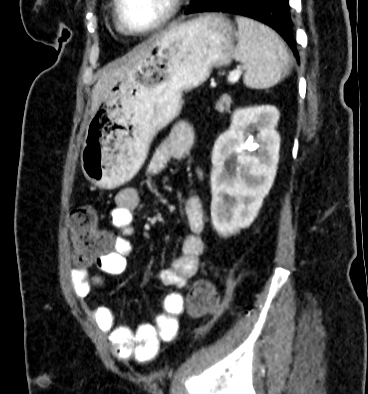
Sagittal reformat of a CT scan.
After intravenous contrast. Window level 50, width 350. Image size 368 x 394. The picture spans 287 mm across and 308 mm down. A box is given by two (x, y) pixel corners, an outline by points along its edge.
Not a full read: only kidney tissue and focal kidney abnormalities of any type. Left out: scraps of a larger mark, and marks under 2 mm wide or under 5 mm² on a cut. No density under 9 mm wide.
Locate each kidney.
The left renal parenchyma is at (209, 103)-(282, 238).
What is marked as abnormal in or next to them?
The left kidney shows no marked focal lesion here.